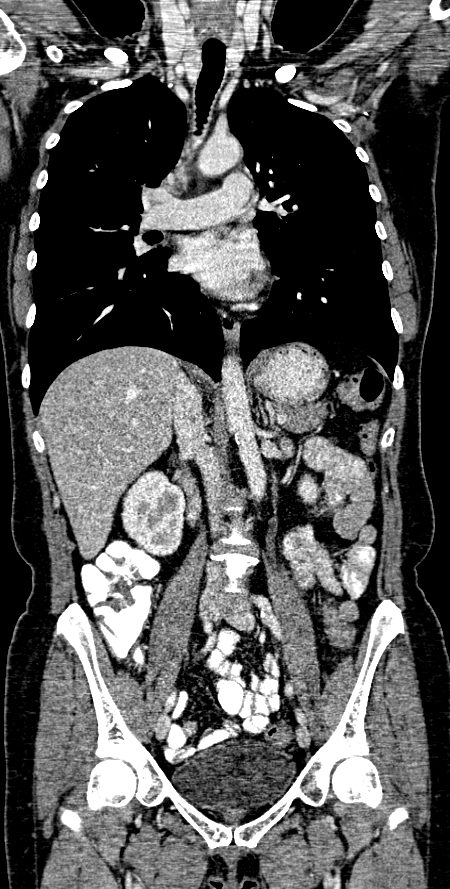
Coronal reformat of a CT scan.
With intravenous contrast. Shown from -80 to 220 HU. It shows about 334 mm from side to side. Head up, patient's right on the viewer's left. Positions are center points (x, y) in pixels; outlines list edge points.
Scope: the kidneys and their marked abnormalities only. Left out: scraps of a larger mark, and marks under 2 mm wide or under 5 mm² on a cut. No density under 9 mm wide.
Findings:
Right kidney tissue: outline (149, 473) (160, 473) (165, 475) (169, 482) (182, 490) (184, 500) (186, 503) (183, 511) (183, 522) (180, 542) (173, 552) (166, 555) (158, 555) (147, 551) (145, 545) (137, 542) (128, 531) (126, 526) (124, 508) (126, 505) (128, 494) (130, 490) (140, 480) (141, 477). Left kidney tissue: outline (305, 475) (308, 475) (314, 481) (317, 486) (317, 493) (315, 495) (314, 499) (304, 499) (299, 493) (300, 481) (302, 477).
No focal abnormality is marked in either kidney on this image.